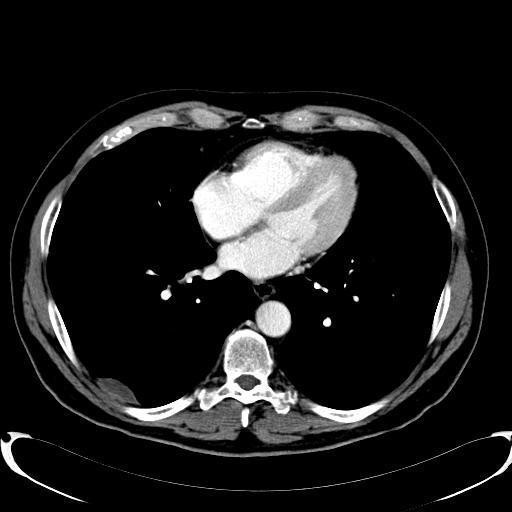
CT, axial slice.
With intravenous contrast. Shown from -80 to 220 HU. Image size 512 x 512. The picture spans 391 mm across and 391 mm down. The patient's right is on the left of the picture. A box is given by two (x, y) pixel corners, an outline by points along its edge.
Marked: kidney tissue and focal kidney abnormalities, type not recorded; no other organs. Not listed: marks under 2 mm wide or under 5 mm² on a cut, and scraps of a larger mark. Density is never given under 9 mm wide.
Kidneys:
This slice is roughly 12 cm above the level of the kidney and shows no kidney.